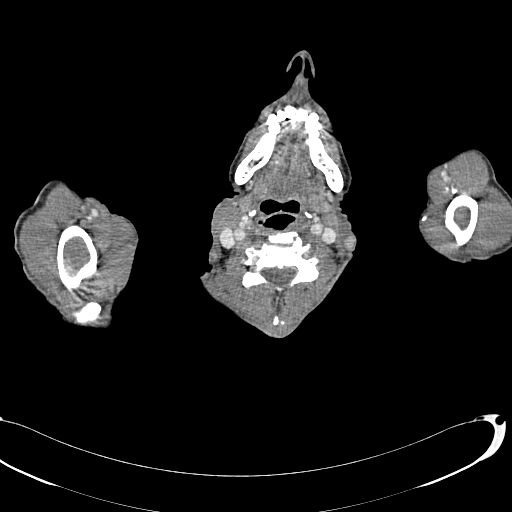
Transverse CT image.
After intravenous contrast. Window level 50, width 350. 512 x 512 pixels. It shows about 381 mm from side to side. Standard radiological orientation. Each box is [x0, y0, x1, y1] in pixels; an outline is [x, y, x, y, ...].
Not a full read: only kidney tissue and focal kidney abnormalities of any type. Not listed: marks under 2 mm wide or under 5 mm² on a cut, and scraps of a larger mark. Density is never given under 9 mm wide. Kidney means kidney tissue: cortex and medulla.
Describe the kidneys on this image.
The slice lies above the level of the kidney, by about 38 cm; no kidney tissue is cut.